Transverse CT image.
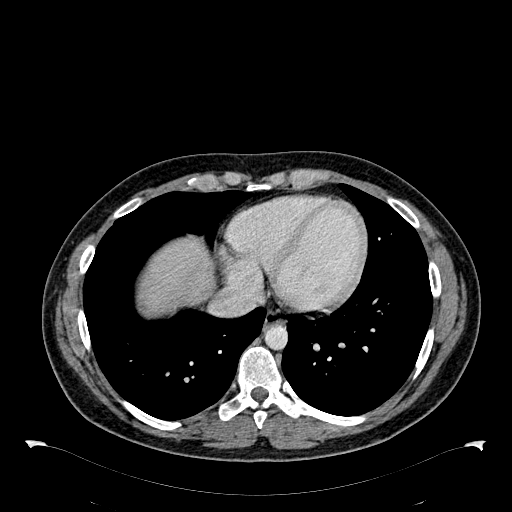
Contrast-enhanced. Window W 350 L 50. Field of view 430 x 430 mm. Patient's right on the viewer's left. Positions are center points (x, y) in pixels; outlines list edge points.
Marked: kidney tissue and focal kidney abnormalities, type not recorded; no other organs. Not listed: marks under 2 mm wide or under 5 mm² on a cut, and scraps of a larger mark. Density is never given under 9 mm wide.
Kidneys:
The slice lies above the level of the kidneys, by roughly 8 cm; no kidney tissue is cut.